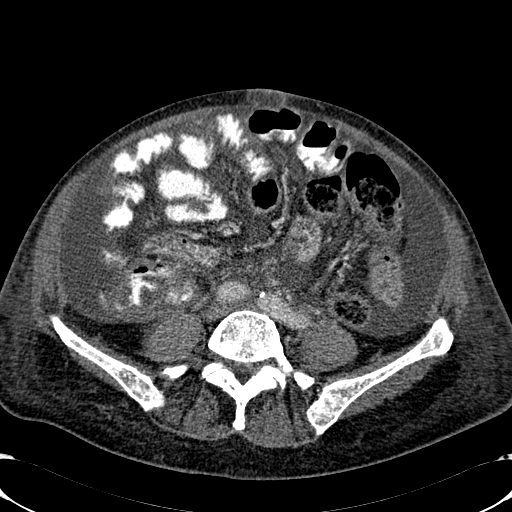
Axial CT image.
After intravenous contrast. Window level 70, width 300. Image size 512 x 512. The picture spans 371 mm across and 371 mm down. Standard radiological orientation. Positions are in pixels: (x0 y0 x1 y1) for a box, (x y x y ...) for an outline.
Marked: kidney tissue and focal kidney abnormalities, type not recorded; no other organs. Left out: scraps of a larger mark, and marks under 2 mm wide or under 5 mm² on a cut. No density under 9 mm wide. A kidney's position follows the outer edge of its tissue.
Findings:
This slice is roughly 3 cm below the level of the kidneys and shows no kidney.